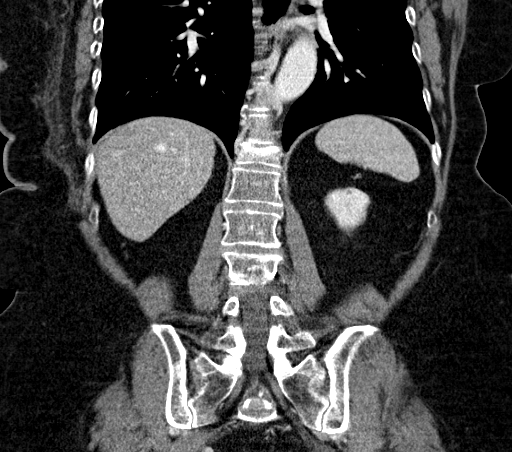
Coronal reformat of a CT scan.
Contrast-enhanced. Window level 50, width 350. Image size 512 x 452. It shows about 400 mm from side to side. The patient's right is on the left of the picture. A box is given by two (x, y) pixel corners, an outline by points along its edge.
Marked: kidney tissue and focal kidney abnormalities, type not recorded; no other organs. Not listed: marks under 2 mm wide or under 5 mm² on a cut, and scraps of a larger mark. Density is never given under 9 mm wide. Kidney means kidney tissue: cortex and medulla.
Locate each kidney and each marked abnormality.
No right kidney on this image. The left renal parenchyma is at (325, 186)-(371, 231).